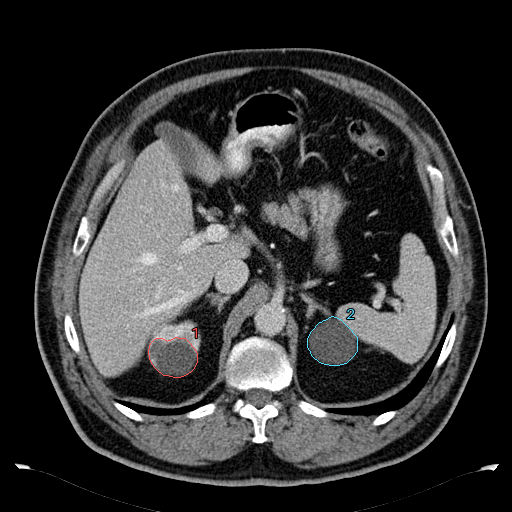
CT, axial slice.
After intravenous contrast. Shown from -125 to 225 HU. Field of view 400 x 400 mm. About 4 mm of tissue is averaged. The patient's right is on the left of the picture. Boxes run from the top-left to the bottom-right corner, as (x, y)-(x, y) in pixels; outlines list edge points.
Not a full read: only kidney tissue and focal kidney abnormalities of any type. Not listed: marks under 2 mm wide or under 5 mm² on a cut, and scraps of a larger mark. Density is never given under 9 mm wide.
Right kidney tissue: outline (185, 322) (193, 323) (198, 328) (200, 333) (198, 354) (195, 353) (194, 350) (185, 340) (176, 339) (167, 343) (162, 340) (157, 340) (151, 343) (154, 335) (162, 327) (166, 325) (182, 324), cut through its upper third. No left kidney tissue is outlined on this cut, only the focal abnormality.
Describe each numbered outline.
1. The right kidney has a focal abnormality of 37 mm, posterior part, about 10 HU inside, hypodense to the adjacent parenchyma (110 HU).
2. The left kidney has a focal abnormality of 38 mm, about 5 HU inside, close to water in density.